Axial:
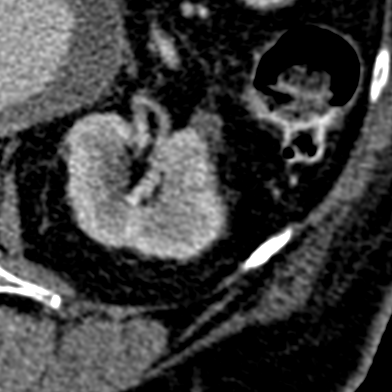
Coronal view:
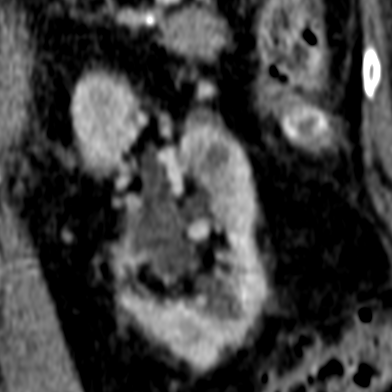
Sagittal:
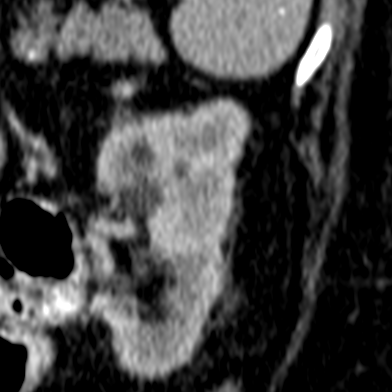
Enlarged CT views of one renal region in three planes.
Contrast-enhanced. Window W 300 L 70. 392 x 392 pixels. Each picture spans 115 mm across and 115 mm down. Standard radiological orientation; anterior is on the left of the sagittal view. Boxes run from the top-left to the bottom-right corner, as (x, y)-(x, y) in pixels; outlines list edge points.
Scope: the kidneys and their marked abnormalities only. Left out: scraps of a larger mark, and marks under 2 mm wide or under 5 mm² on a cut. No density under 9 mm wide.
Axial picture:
The left renal parenchyma is at (63, 111)-(230, 261), at the level of its upper third.
Left renal focal lesion, at (57, 140)-(75, 160); smaller than 5 mm in this plane.
Focal lesion of the left kidney, anterolateral part, 10 x 7 mm, at (191, 108)-(225, 138).
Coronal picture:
Left kidney tissue: in two parts, outline (94, 70) (118, 77) (131, 87) (137, 95) (144, 113) (136, 115) (131, 119) (130, 139) (127, 145) (115, 152) (109, 166) (100, 169) (89, 167) (86, 164) (71, 115) (71, 100) (75, 85) (83, 75) and outline (190, 116) (194, 118) (194, 123) (198, 126) (222, 127) (236, 139) (248, 156) (260, 209) (254, 241) (266, 279) (266, 298) (261, 314) (246, 339) (233, 349) (226, 351) (214, 368) (203, 373) (192, 370) (180, 361) (162, 343) (155, 340) (147, 331) (129, 318) (123, 308) (122, 299) (123, 291) (131, 294) (139, 294) (142, 291) (147, 291) (149, 296) (157, 303) (172, 305) (196, 295) (205, 295) (210, 301) (209, 312) (211, 314) (225, 320) (233, 320) (237, 317) (232, 309) (231, 297) (225, 293) (218, 282) (221, 277) (216, 272) (217, 264) (226, 255) (226, 241) (218, 226) (206, 215) (203, 194) (196, 187) (193, 180) (182, 170) (178, 161) (180, 133) (185, 118).
- The left kidney has a focal lesion of 8 x 4 mm, medial part, at (115, 277)-(147, 297).
- Focal lesion of the left kidney, lateral part, 9 x 5 mm, at (192, 109)-(225, 128).
- Focal lesion of the left kidney, lower third, 15 x 9 mm, outline (203, 280) (212, 280) (223, 286) (225, 291) (232, 297) (232, 307) (237, 319) (222, 320) (208, 313) (210, 303) (207, 298) (199, 294) (197, 290) (198, 284).
- 9 x 7 mm focal lesion of the left kidney, lateral part, at (201, 140)-(233, 169).
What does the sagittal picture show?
Left kidney tissue: outline (215, 97) (234, 99) (248, 112) (251, 119) (250, 139) (237, 169) (236, 208) (226, 242) (226, 278) (223, 294) (215, 305) (208, 324) (201, 334) (193, 360) (188, 362) (181, 371) (174, 372) (165, 381) (139, 381) (132, 377) (118, 360) (112, 342) (112, 334) (101, 318) (96, 297) (98, 295) (109, 295) (115, 300) (118, 300) (127, 296) (140, 310) (149, 315) (157, 315) (161, 312) (166, 299) (168, 278) (163, 263) (156, 257) (146, 211) (136, 200) (133, 200) (125, 212) (115, 214) (105, 201) (105, 196) (99, 191) (96, 176) (99, 153) (104, 138) (116, 126) (132, 126) (136, 123) (139, 116) (202, 105).
The left kidney has a focal lesion of 11 x 8 mm, anterior lower third, at (95, 272)-(136, 304).
7 x 5 mm focal lesion of the left kidney, anterior part, at (111, 109)-(138, 128).
Focal lesion of the left kidney, anterior part, 9 x 9 mm, at (120, 134)-(154, 167).
Focal lesion of the left kidney, at (171, 160)-(190, 179); smaller than 5 mm in this plane.
The focal lesion at (191, 108)-(225, 138) (axial), (192, 109)-(225, 128) (coronal) and (111, 109)-(138, 128) (sagittal) is one and the same: left kidney, anterolateral part, at the junction of the middle third and upper third, 9 mm wide, 8 mm deep and 4 mm tall on these cuts.